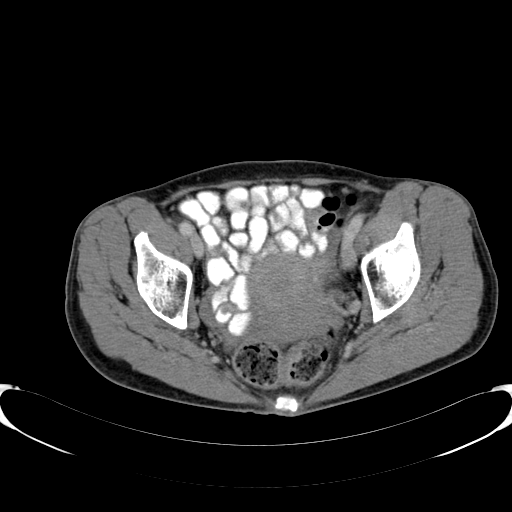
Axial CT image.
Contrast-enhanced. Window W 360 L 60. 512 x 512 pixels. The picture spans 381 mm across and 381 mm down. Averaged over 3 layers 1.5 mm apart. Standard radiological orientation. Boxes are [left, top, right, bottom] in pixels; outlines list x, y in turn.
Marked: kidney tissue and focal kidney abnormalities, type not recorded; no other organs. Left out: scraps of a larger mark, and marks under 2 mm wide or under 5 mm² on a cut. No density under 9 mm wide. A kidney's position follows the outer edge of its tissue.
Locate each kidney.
The slice lies below the level of the kidneys, by about 11 cm; no kidney tissue is cut.
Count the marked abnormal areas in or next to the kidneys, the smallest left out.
None.